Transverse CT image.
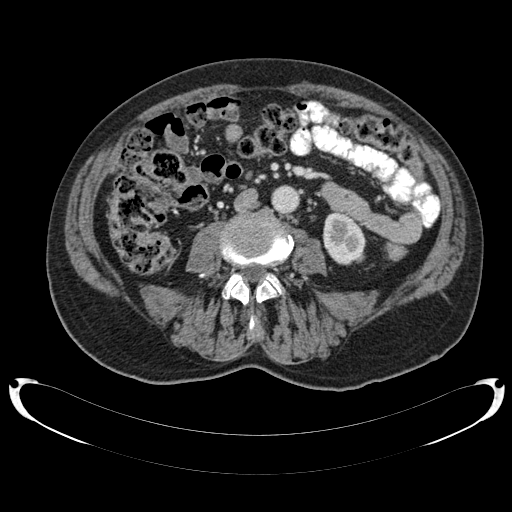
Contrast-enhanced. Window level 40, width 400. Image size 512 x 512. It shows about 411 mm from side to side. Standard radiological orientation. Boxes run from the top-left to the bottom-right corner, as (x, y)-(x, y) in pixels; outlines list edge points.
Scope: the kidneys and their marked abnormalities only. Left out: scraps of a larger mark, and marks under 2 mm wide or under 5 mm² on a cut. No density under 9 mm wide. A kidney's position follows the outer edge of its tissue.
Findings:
No right kidney on this image. Left kidney tissue: (321, 211)-(367, 267); the slice crosses its lower pole.
No focal abnormality is marked in the left kidney on this image.